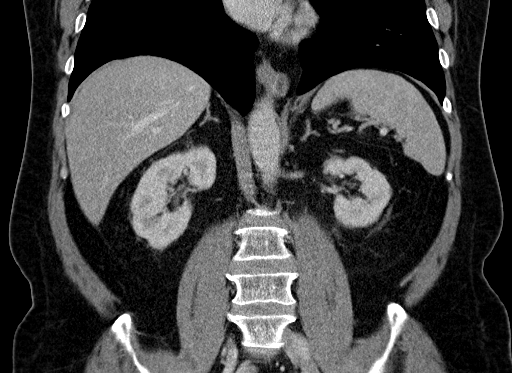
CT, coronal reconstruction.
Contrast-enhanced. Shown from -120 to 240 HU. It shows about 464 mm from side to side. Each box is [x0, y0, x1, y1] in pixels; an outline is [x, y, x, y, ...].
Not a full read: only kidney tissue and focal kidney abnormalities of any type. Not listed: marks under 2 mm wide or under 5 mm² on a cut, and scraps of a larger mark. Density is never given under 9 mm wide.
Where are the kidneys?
Right kidney tissue: [129, 145, 218, 251]. Left kidney [323, 156, 393, 228].
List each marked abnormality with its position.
No focal abnormality is marked in either kidney on this image.